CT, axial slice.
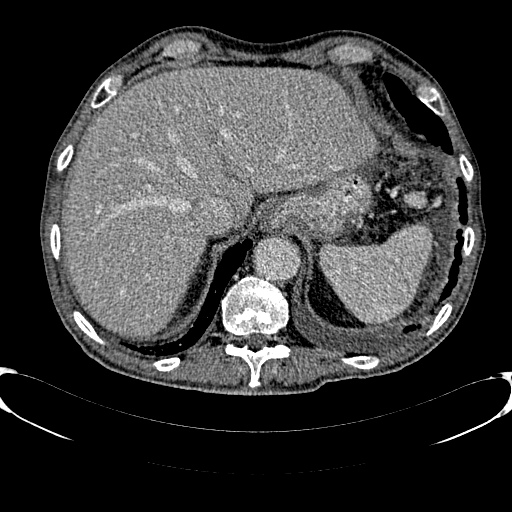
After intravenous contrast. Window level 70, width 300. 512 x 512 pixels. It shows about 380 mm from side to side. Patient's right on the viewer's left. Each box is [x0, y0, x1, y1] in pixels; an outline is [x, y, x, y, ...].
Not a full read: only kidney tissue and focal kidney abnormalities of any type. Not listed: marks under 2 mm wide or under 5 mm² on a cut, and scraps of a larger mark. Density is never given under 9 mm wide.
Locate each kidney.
The slice lies above the level of the kidneys, by less than 3 cm; no kidney tissue is cut.
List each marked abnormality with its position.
None.